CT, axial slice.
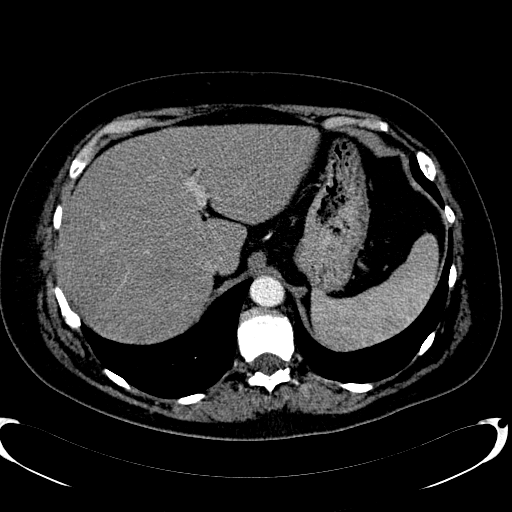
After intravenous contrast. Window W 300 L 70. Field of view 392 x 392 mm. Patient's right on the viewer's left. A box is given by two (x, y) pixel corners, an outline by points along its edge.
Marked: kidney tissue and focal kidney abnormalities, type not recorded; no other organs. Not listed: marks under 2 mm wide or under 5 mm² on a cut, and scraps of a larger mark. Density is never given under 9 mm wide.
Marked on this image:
The slice lies above the level of the kidneys, by roughly 4 cm; no kidney tissue is cut.